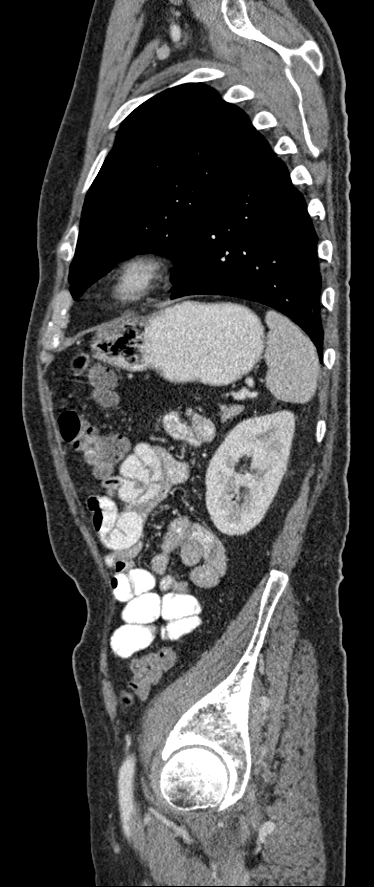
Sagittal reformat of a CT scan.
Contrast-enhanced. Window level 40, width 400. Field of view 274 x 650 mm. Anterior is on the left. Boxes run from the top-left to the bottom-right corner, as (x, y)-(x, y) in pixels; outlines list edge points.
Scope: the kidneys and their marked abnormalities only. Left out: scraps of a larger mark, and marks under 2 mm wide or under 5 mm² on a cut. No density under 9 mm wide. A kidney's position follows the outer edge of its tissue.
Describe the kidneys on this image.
Left kidney tissue: (203, 409)-(297, 537).
No focal abnormality is recorded in the left kidney on this cut.